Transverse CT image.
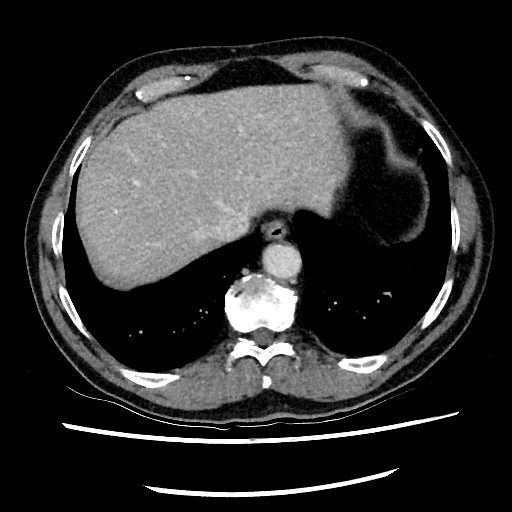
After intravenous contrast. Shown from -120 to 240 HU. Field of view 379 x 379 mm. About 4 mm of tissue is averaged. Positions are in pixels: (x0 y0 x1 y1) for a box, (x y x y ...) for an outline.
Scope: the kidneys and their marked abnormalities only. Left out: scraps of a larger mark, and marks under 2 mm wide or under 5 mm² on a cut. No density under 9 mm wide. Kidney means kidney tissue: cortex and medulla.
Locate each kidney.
This slice is roughly 6 cm above the level of the kidneys and shows no kidney.
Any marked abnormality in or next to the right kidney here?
No.
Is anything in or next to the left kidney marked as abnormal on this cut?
No.